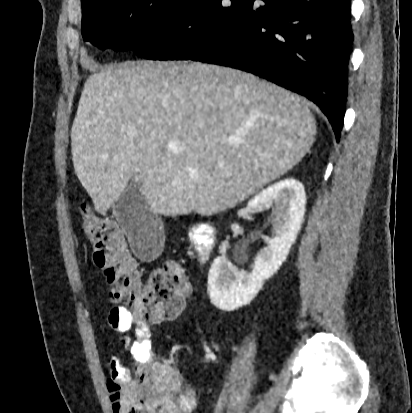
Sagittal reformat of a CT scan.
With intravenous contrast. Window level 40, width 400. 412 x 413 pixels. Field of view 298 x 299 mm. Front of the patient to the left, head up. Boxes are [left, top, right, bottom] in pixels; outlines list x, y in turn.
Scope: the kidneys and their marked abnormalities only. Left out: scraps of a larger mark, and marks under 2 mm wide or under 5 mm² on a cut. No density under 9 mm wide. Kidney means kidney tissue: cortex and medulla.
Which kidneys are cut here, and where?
Right kidney [205, 176, 308, 311].
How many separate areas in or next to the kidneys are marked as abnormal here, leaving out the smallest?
None.
No focal abnormality is marked in the right kidney on this image.